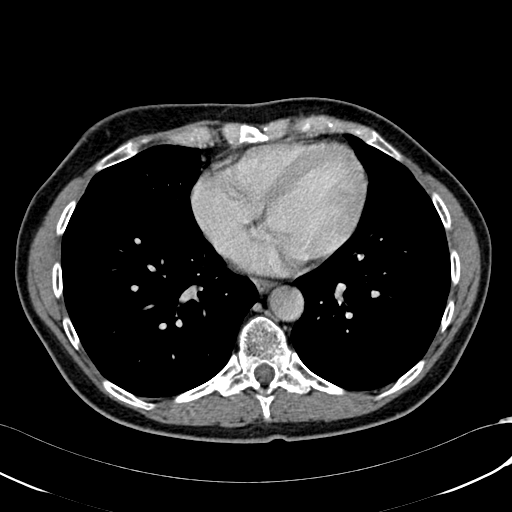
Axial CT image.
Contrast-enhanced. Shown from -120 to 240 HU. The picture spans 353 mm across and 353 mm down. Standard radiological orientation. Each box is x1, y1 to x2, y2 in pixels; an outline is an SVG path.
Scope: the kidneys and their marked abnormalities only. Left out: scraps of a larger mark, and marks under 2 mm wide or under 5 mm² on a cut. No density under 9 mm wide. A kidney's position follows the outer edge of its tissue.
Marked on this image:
No kidney is on this slice, which lies about 8 cm above the level of the kidneys.